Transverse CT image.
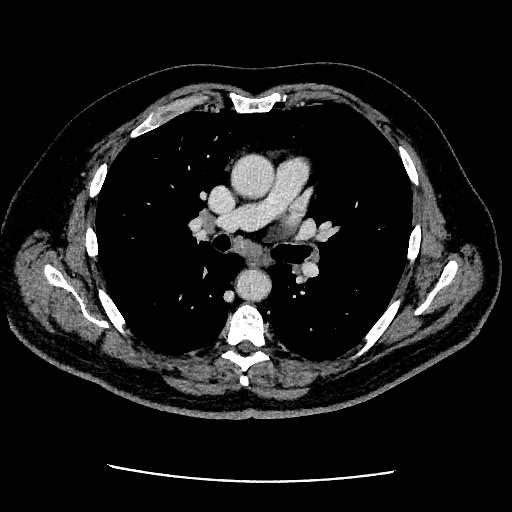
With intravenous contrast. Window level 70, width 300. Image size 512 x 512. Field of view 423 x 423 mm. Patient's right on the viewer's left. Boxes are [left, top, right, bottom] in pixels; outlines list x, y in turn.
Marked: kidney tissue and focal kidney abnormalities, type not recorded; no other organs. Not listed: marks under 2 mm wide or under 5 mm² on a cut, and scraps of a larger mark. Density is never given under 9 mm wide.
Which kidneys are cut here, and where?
This slice is about 15 cm above the level of the kidneys and shows no kidney.
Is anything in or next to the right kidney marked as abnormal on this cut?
No.
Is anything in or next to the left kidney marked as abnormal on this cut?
No.